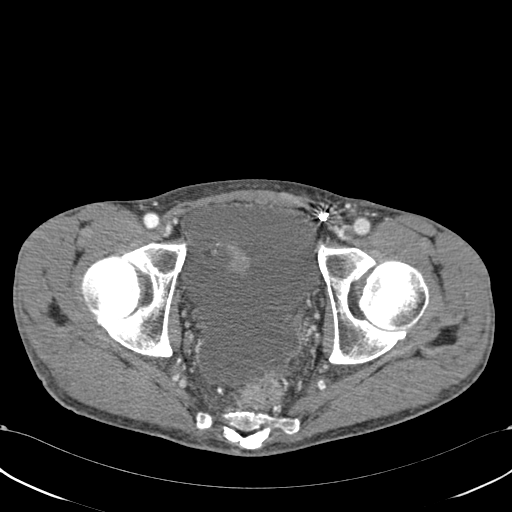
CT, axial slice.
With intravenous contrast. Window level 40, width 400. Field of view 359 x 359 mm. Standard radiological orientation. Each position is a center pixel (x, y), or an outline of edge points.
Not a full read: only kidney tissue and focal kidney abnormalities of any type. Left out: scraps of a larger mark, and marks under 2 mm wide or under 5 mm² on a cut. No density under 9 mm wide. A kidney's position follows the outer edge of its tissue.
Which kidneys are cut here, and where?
No kidney is on this slice, which lies about 14 cm below the level of the kidney.
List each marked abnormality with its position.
None.